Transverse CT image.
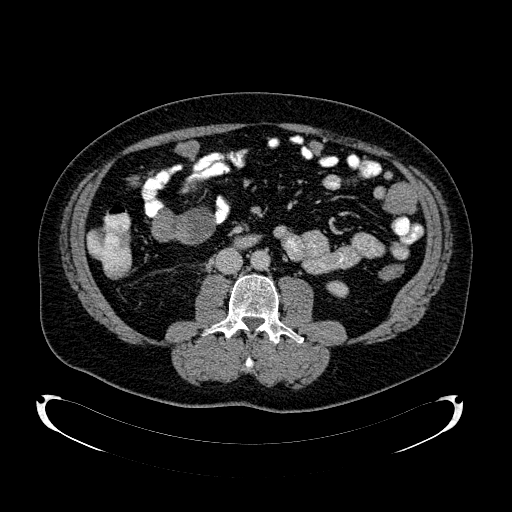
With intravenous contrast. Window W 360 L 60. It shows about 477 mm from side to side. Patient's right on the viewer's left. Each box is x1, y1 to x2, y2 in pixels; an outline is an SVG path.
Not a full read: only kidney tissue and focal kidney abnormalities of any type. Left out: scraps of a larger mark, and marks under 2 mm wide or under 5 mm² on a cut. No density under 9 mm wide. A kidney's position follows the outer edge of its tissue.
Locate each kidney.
The right kidney ends at about this level. Left kidney x1=324 y1=279 x2=350 y2=299; the slice crosses its lower pole.
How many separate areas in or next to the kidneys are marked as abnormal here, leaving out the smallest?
None.
No focal abnormality is marked in the left kidney on this image.